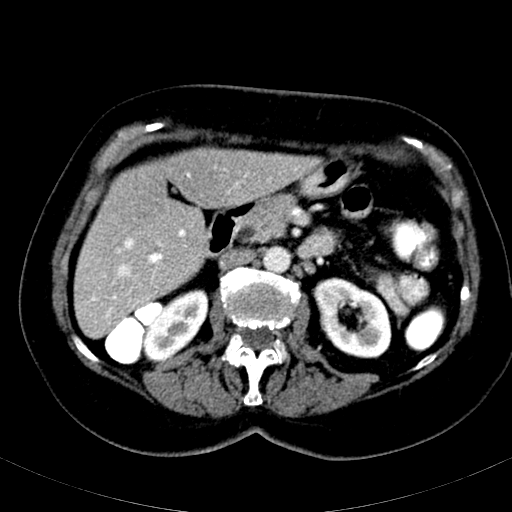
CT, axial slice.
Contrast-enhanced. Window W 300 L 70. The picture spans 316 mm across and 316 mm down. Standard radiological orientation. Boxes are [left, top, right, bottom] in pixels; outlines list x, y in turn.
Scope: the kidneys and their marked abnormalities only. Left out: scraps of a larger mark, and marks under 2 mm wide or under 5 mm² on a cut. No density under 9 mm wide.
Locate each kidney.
Right kidney tissue: [141, 288, 210, 363], cut through its lower pole. The left renal parenchyma is at [312, 277, 393, 358].
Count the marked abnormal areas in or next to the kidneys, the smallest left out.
None.
No focal lesion is recorded in either kidney on this cut.